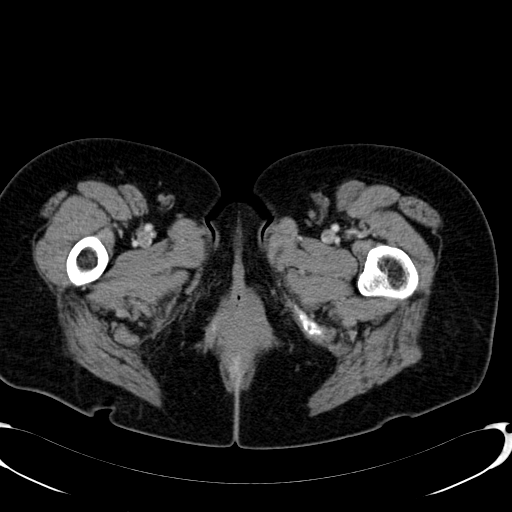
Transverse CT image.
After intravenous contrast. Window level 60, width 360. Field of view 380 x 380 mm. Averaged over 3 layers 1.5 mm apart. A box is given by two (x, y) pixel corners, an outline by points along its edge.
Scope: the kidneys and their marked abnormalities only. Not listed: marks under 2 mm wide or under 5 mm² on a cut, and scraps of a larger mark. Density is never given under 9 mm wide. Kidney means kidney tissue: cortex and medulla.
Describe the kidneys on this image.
The slice lies below the level of the kidneys, by about 22 cm; no kidney tissue is cut.